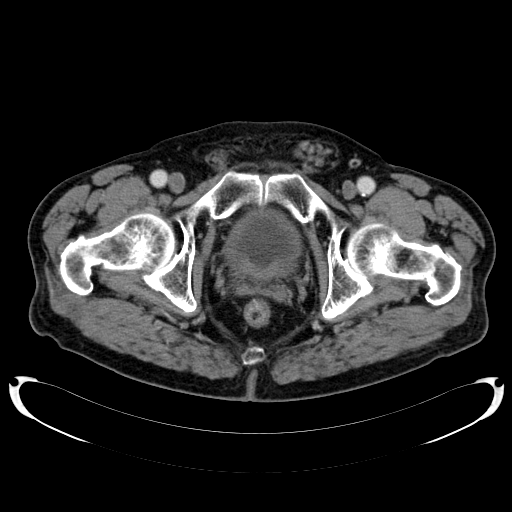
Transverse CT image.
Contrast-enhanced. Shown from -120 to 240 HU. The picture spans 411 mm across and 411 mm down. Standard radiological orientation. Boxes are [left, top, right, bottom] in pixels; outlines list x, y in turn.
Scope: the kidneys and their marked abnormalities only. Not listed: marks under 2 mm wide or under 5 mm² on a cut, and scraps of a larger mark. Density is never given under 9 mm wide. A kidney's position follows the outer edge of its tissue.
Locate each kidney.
This slice is roughly 16 cm below the level of the kidneys and shows no kidney.
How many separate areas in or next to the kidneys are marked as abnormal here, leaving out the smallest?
None.